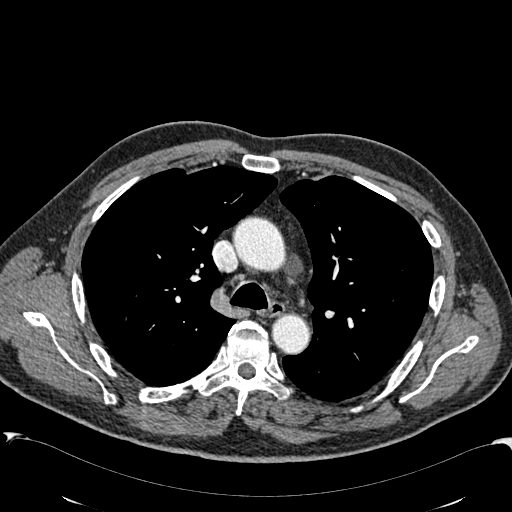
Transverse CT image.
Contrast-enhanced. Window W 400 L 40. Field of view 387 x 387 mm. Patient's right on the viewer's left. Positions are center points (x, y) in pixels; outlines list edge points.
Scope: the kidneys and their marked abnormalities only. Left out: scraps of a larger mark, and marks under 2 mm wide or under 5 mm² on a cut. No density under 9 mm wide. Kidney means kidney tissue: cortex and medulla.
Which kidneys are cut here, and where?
The slice lies above the level of the kidneys, by about 16 cm; no kidney tissue is cut.
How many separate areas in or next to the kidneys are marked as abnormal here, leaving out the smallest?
None.